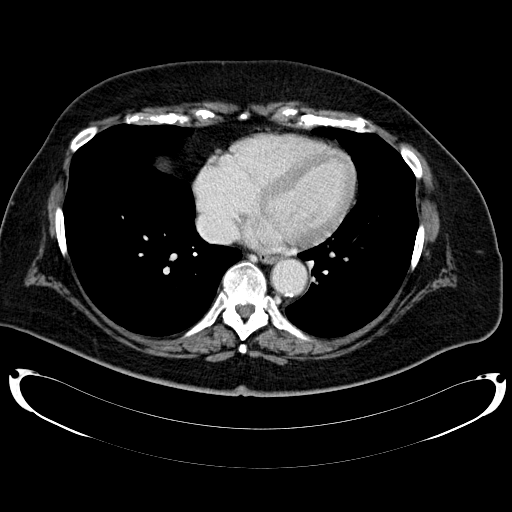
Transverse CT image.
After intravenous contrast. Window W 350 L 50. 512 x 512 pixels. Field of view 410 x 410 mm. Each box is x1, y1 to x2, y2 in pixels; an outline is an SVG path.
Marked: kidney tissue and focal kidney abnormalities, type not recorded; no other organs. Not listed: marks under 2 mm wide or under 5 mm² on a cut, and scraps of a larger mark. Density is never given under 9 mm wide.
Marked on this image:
This slice is roughly 13 cm above the level of the kidney and shows no kidney.